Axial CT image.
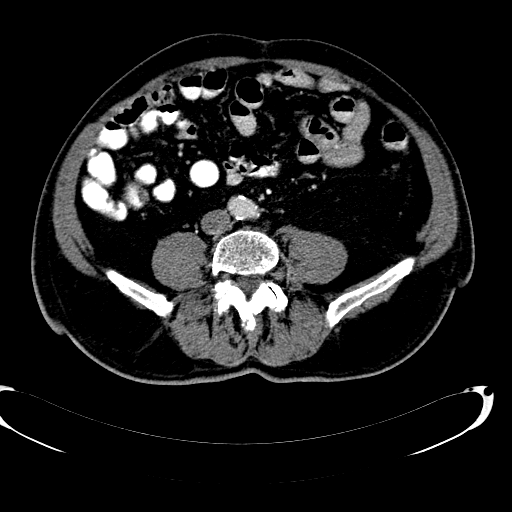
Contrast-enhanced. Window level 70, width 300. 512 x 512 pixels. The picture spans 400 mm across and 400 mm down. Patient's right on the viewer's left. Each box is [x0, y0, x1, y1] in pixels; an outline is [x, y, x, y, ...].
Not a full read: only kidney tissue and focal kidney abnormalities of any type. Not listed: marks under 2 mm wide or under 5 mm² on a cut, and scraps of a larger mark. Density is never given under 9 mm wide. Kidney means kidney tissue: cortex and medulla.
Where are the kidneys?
No kidney is on this slice, which lies about 3 cm below the level of the kidney.
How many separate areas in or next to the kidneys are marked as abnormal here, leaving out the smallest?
None.